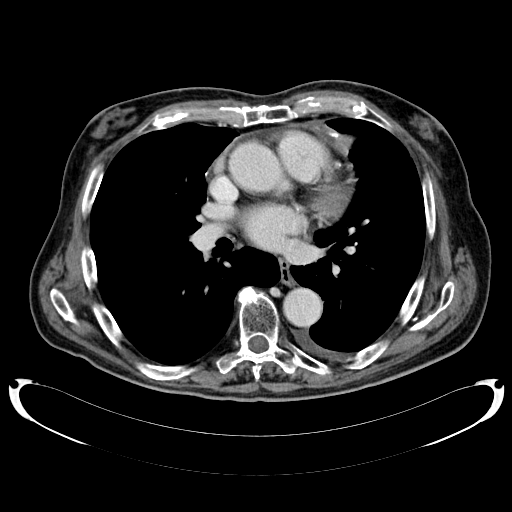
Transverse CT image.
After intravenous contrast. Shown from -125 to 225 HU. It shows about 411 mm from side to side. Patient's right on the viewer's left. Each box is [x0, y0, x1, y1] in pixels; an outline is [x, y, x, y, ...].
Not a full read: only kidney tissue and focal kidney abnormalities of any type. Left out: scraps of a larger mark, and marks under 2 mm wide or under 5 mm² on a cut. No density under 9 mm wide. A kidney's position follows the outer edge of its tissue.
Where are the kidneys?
The slice lies above the level of the kidneys, by roughly 13 cm; no kidney tissue is cut.
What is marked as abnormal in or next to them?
None.